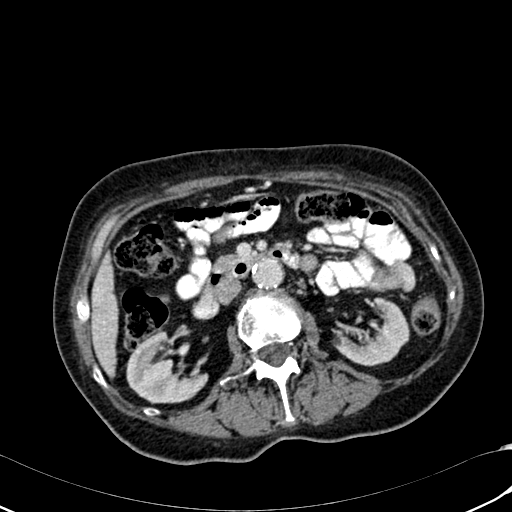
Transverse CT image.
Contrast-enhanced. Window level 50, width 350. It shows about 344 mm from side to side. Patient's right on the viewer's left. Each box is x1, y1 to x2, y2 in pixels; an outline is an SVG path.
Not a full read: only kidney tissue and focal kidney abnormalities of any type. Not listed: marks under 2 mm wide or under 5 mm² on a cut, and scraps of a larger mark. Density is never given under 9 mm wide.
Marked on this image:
Right kidney tissue: x1=125 y1=330 x2=209 y2=405; the slice crosses its mid portion. Left kidney x1=335 y1=297 x2=412 y2=368.
Focal lesion of the left kidney, at x1=331 y1=336 x2=342 y2=348; only its edge is cut here.
No focal abnormality is marked in the right kidney on this image.